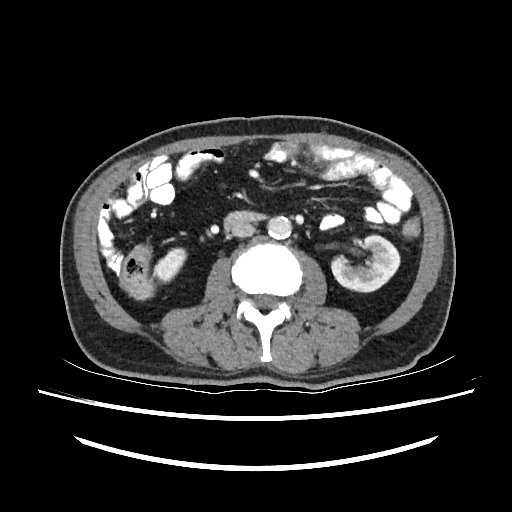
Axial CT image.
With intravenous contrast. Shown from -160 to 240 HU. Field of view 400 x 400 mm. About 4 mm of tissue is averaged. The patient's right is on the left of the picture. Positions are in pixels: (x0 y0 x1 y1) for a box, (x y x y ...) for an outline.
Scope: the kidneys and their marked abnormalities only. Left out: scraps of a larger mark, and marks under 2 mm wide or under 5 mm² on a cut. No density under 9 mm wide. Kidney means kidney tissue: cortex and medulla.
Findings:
The right renal parenchyma is at (154 247 188 284), cut through its lower third. The left renal parenchyma is at (329 233 402 294); the slice crosses its middle third.
No focal abnormality is marked in either kidney on this image.